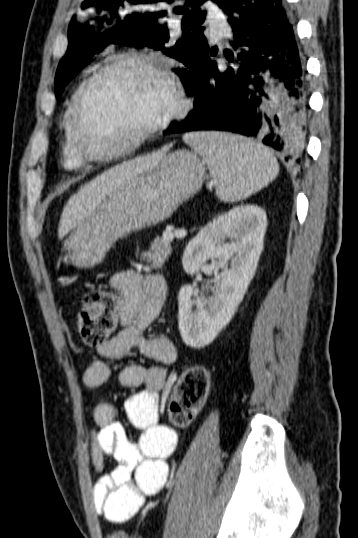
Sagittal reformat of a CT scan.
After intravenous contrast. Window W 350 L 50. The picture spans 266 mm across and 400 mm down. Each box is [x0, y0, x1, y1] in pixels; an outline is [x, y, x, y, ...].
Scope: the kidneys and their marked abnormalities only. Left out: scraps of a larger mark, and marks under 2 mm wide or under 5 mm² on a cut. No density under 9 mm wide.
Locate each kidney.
Left kidney [176, 202, 269, 351].
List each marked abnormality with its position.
No abnormality is recorded in the left kidney on this cut.